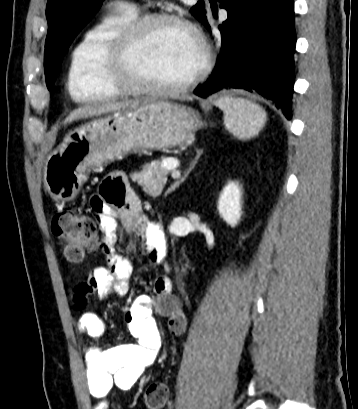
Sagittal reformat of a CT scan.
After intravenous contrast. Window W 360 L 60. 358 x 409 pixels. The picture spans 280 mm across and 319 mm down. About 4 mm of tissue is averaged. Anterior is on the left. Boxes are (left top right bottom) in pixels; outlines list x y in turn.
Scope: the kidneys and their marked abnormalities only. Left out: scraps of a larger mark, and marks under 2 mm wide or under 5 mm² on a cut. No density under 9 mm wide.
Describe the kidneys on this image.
The left renal parenchyma is at (215 179 244 228).
No focal abnormality is marked in the left kidney on this image.